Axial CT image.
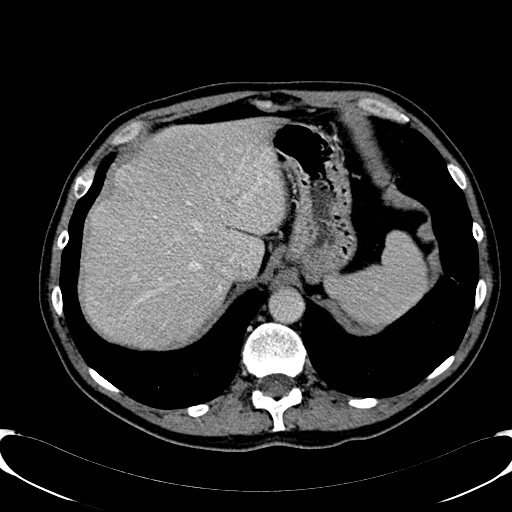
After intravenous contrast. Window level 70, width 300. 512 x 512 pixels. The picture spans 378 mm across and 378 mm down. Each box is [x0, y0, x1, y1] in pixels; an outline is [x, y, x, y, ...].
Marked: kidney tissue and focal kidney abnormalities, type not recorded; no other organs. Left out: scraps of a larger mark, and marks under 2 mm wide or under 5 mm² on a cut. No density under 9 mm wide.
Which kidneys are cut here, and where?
The slice lies above the level of the kidney, by roughly 3 cm; no kidney tissue is cut.
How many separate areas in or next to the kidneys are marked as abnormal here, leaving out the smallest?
None.